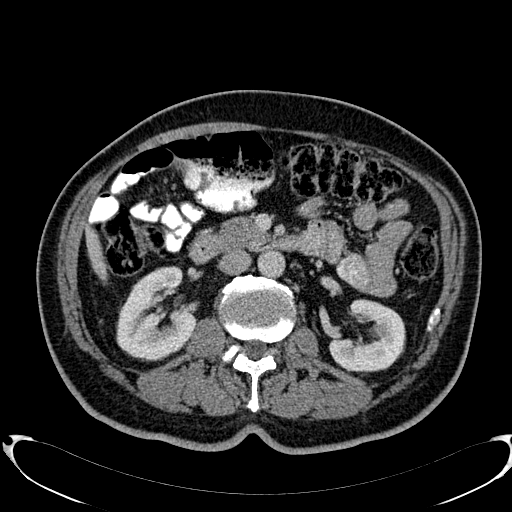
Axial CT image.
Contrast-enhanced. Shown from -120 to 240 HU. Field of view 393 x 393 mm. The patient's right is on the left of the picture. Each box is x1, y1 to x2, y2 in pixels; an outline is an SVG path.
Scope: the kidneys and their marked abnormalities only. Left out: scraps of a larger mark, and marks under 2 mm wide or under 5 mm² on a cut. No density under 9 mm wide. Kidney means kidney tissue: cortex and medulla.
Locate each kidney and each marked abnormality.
The right renal parenchyma is at x1=115 y1=265 x2=197 y2=363, cut through its middle third. Left kidney x1=328 y1=298 x2=407 y2=373, at the level of its middle third.
No focal abnormality is recorded in either kidney on this cut.